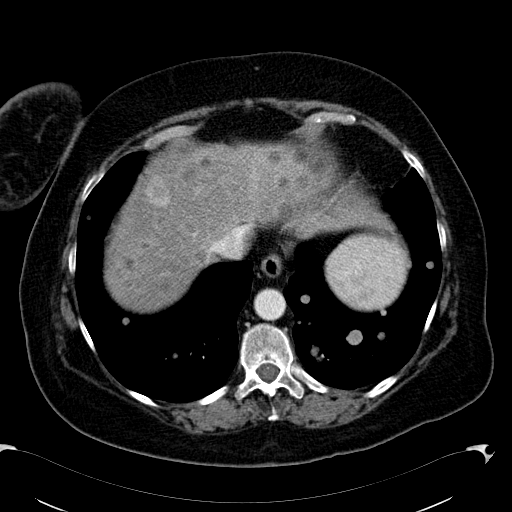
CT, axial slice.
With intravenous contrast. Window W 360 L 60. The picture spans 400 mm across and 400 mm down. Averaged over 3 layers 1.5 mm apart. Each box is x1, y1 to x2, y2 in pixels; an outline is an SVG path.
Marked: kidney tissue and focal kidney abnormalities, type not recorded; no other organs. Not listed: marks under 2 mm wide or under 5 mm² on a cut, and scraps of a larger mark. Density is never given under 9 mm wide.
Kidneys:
This slice is about 3 cm above the level of the kidneys and shows no kidney.